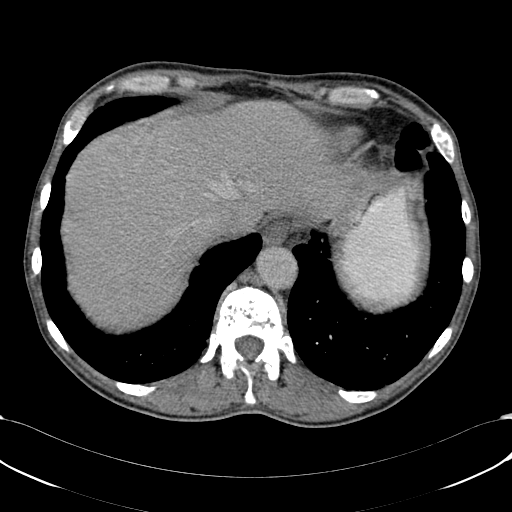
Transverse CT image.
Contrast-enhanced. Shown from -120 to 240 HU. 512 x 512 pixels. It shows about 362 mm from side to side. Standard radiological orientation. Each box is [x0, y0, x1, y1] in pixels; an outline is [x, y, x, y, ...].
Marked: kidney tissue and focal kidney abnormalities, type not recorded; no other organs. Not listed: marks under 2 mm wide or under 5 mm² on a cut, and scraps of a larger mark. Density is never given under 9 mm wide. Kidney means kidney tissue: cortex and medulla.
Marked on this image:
The slice lies above the level of the kidneys, by roughly 3 cm; no kidney tissue is cut.